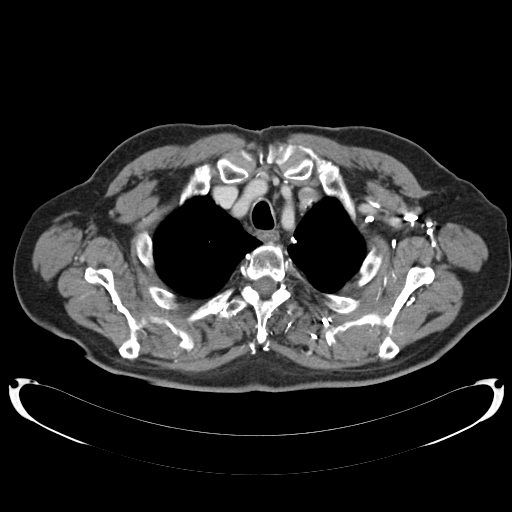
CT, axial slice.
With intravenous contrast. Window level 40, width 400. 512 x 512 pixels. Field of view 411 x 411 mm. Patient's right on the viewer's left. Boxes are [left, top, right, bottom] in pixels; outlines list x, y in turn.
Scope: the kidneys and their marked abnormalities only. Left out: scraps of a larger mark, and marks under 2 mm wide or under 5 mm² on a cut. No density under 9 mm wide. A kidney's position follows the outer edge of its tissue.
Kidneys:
This slice is about 24 cm above the level of the kidneys and shows no kidney.